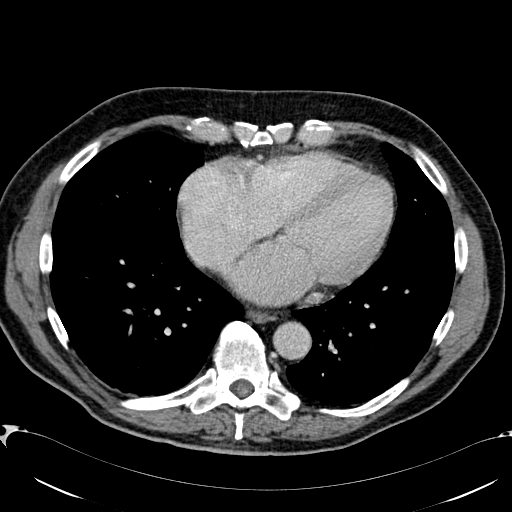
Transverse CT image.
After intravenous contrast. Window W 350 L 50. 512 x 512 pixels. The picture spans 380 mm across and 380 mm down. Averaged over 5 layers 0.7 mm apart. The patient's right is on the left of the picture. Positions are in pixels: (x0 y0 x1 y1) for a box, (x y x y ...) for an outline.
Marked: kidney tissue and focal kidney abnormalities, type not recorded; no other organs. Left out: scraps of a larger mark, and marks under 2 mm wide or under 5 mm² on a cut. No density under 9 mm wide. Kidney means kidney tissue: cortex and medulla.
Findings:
No kidney is on this slice, which lies about 10 cm above the level of the kidney.